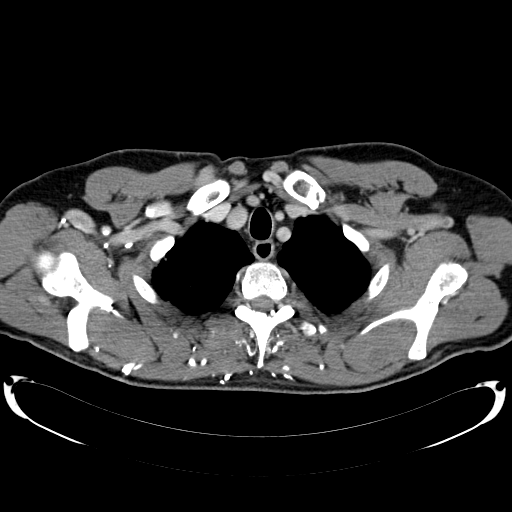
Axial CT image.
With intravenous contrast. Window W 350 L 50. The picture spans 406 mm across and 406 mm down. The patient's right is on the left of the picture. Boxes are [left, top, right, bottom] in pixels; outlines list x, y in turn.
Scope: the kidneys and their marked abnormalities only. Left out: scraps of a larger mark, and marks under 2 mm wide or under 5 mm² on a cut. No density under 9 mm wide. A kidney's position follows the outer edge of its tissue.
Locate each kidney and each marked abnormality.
This slice is roughly 27 cm above the level of the kidneys and shows no kidney.